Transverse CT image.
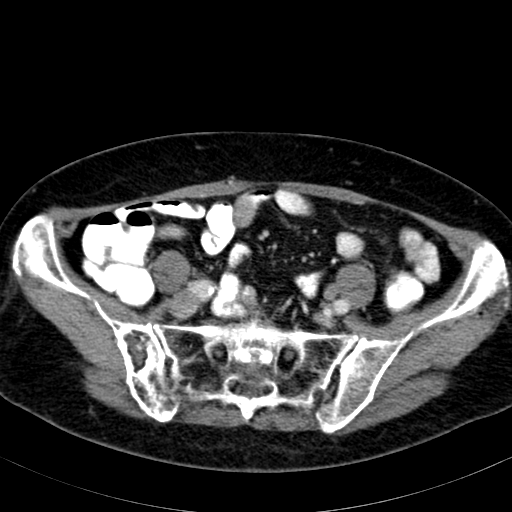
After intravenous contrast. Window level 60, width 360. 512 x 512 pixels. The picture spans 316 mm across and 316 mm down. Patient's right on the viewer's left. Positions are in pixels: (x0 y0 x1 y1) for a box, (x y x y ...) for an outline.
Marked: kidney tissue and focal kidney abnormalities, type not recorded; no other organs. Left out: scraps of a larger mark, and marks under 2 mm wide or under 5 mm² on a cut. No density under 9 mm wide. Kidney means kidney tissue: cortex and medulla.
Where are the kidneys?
This slice is about 8 cm below the level of the kidneys and shows no kidney.
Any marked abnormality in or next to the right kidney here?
No.
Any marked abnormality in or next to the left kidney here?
No.